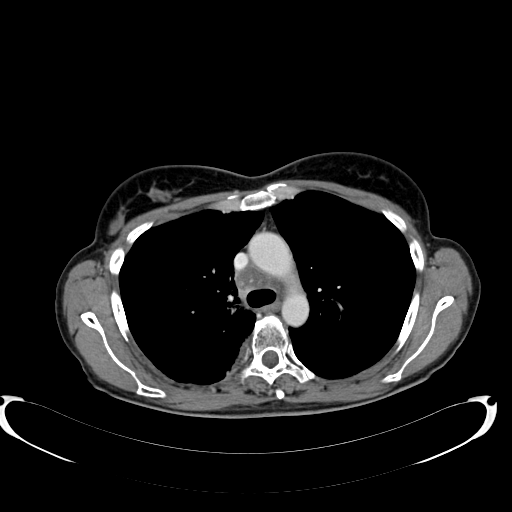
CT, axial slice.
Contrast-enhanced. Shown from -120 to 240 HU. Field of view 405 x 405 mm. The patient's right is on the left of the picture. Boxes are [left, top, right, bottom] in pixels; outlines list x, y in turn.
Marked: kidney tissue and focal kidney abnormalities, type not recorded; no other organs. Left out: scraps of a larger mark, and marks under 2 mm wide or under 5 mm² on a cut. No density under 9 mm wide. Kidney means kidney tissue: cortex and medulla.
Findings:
The slice lies above the level of the kidney, by about 18 cm; no kidney tissue is cut.